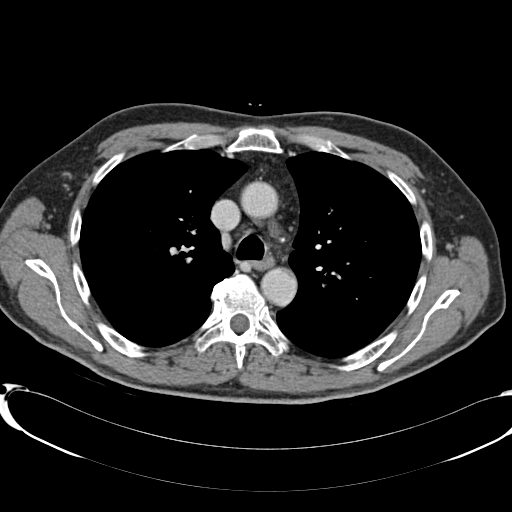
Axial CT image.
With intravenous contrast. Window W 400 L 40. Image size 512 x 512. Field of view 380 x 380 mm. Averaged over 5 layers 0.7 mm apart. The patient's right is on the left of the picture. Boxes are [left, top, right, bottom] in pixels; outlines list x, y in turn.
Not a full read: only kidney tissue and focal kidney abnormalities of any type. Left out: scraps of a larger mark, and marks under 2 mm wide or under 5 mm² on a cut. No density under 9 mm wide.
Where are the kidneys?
The slice lies above the level of the kidney, by roughly 23 cm; no kidney tissue is cut.
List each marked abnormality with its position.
None.